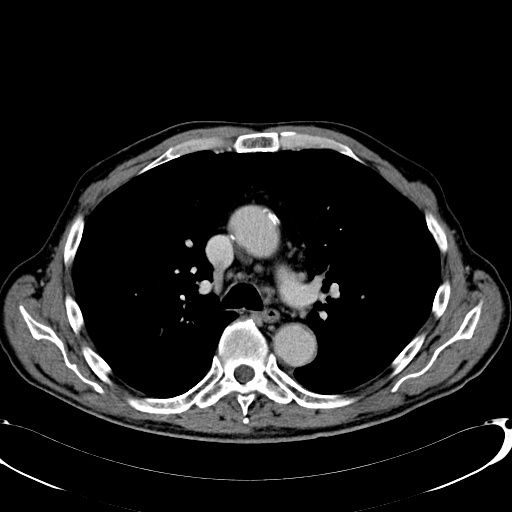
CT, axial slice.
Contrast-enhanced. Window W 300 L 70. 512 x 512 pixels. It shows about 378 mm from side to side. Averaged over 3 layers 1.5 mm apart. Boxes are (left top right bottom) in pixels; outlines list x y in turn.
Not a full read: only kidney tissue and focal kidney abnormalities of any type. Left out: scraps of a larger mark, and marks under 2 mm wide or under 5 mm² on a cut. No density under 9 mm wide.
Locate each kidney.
No kidney is on this slice, which lies about 20 cm above the level of the kidneys.
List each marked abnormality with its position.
None.